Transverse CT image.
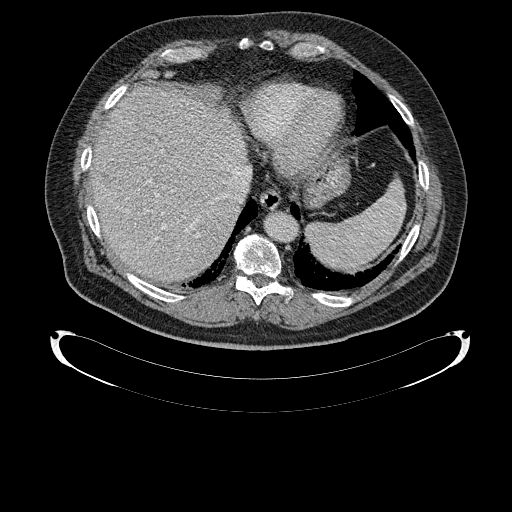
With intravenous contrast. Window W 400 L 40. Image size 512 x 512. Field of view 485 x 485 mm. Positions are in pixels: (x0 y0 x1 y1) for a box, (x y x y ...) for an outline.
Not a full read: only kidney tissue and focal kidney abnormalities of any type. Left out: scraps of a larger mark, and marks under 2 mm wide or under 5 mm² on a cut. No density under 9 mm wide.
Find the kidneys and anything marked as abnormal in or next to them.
This slice is roughly 6 cm above the level of the kidneys and shows no kidney.